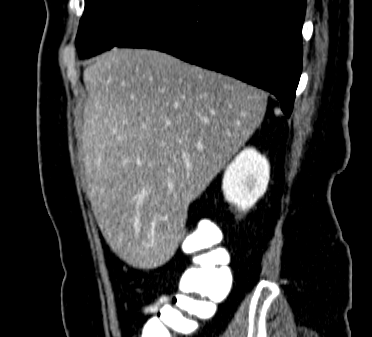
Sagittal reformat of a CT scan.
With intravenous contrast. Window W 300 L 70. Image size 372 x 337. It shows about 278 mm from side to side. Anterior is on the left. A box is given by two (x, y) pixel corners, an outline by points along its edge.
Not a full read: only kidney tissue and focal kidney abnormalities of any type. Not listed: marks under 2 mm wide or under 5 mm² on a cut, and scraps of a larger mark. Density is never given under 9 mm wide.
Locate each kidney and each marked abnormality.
The right renal parenchyma is at (220, 144)-(273, 218).
The right kidney shows no marked focal abnormality here.